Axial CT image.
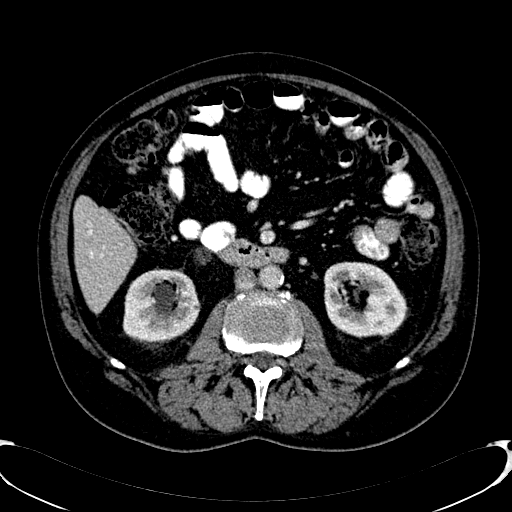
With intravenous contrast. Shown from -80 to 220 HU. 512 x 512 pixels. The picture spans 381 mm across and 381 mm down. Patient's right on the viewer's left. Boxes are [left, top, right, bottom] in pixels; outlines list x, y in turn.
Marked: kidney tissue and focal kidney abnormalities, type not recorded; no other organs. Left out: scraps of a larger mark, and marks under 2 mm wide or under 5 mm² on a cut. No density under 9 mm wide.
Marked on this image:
Right kidney tissue: outline [152, 270, 175, 270, 187, 275, 194, 282, 196, 299, 201, 305, 201, 311, 198, 314, 198, 317, 196, 318, 195, 323, 192, 325, 191, 328, 182, 333, 181, 335, 174, 337, 171, 340, 162, 341, 161, 343, 148, 343, 147, 341, 134, 339, 133, 337, 126, 335, 125, 330, 123, 329, 125, 316, 125, 297, 126, 293, 128, 292, 129, 286, 140, 275]. Left kidney tissue: outline [341, 262, 360, 262, 368, 263, 369, 265, 374, 265, 390, 275, 391, 279, 395, 282, 396, 287, 402, 293, 404, 300, 406, 301, 406, 316, 404, 317, 403, 323, 390, 335, 375, 335, 360, 337, 353, 336, 341, 331, 332, 323, 331, 319, 328, 316, 325, 306, 324, 278, 325, 273, 327, 272, 329, 267].
No focal abnormality is marked in either kidney on this image.